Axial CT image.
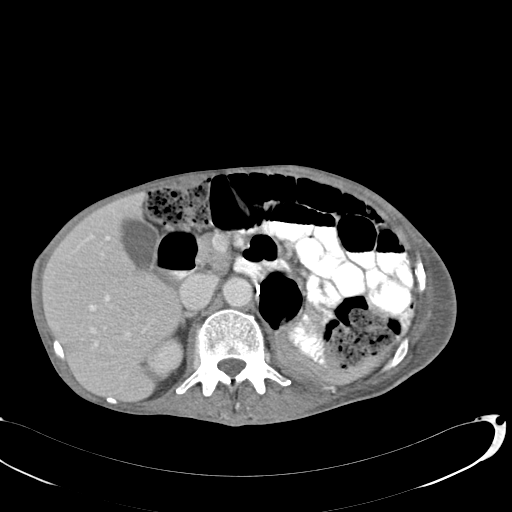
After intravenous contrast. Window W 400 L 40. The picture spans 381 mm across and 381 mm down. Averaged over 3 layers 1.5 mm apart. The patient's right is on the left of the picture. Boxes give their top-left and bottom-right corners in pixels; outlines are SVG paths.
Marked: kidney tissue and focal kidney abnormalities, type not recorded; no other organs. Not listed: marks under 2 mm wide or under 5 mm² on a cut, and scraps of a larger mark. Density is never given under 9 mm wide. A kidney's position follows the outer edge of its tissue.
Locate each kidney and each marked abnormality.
Right kidney x1=147 y1=338 x2=185 y2=377, at the level of its upper pole. No left kidney on this image.
No focal abnormality is marked in the right kidney on this image.